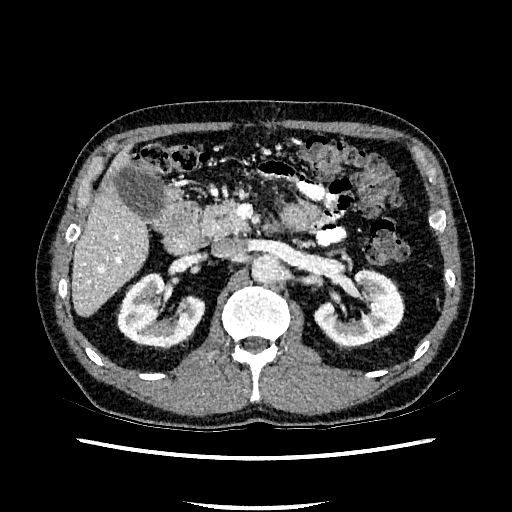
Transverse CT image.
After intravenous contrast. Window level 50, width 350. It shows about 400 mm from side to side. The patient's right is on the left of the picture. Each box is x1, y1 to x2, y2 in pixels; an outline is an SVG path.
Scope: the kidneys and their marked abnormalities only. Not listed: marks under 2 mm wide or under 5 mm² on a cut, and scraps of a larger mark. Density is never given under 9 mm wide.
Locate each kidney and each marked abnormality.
Right kidney tissue: x1=116 y1=272 x2=207 y2=349, at the level of its interpolar region. Left kidney x1=313 y1=268 x2=406 y2=349.
No focal abnormality is marked in either kidney on this image.